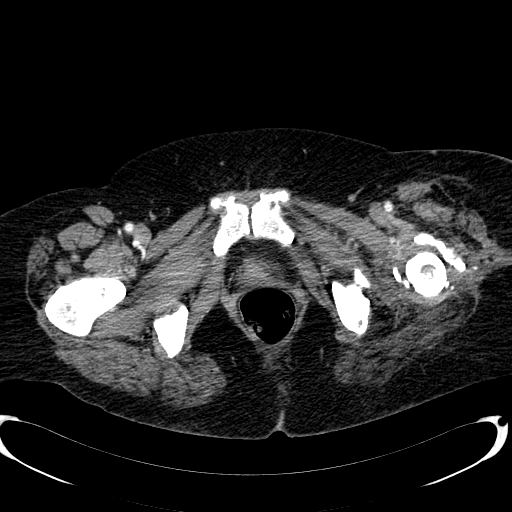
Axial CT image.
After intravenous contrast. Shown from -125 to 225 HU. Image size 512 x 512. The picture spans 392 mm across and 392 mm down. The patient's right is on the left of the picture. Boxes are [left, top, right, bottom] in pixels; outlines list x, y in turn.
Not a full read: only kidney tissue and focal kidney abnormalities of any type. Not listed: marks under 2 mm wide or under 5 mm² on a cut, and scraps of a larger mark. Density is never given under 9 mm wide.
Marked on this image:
No kidney is on this slice, which lies about 22 cm below the level of the kidneys.